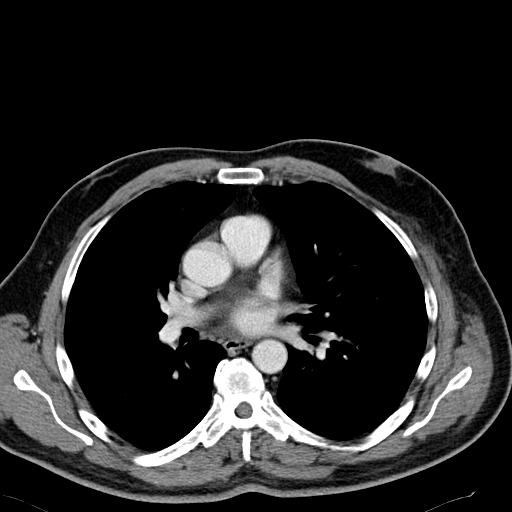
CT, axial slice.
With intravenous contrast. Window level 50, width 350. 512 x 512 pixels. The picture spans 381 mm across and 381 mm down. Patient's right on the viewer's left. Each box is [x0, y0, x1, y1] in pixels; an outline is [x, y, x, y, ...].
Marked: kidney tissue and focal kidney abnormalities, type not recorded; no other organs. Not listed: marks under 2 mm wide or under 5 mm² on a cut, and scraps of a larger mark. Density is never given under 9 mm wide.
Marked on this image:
The slice lies above the level of the kidneys, by roughly 14 cm; no kidney tissue is cut.